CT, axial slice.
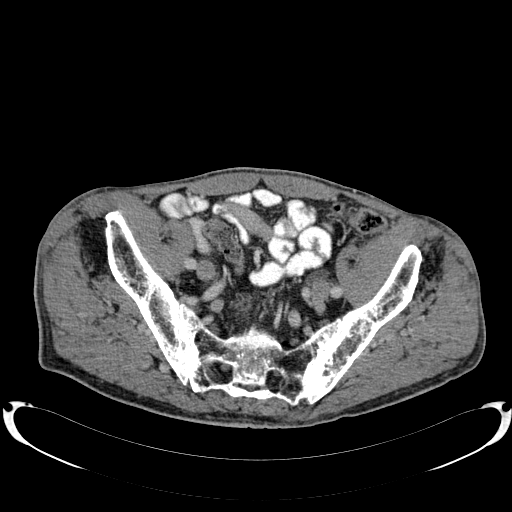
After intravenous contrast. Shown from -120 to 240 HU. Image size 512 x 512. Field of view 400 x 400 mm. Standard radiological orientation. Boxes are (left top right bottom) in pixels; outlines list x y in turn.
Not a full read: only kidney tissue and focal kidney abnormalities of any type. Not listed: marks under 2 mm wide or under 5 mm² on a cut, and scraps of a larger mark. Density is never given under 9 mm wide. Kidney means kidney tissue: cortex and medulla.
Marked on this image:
The slice lies below the level of the kidneys, by roughly 9 cm; no kidney tissue is cut.